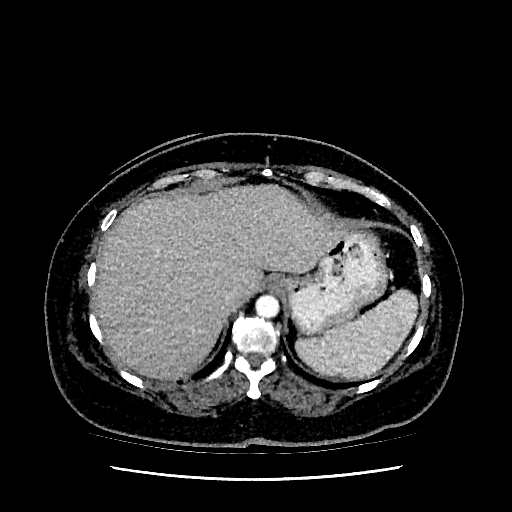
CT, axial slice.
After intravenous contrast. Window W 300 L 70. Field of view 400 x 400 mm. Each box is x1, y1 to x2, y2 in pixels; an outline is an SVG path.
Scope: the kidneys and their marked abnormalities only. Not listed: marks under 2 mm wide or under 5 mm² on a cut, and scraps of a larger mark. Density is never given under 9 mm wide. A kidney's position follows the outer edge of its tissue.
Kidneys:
This slice is roughly 3 cm above the level of the kidneys and shows no kidney.